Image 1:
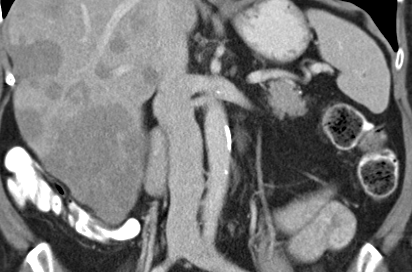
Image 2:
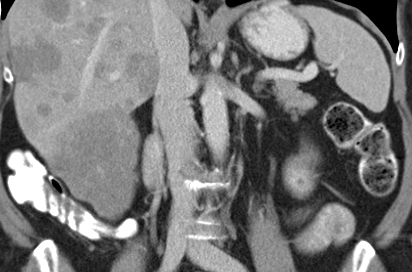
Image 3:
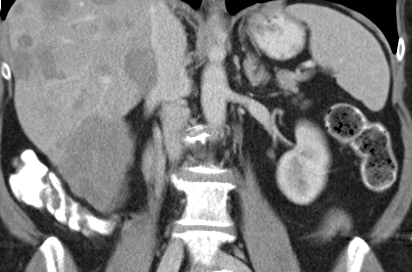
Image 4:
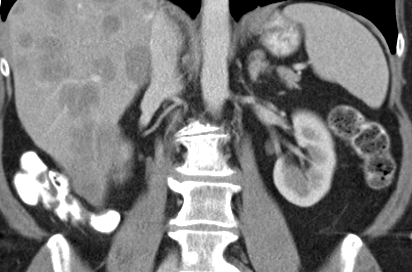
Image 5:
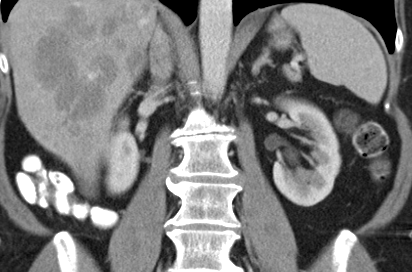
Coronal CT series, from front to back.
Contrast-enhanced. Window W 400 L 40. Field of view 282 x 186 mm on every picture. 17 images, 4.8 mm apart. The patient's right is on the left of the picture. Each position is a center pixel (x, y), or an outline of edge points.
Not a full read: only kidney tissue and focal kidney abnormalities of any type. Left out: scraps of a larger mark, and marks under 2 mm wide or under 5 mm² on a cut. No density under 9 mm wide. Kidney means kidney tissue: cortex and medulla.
Left kidney: first seen on image 2. Right kidney: first seen on image 5. Images 1 to 5: no focal lesion recorded.
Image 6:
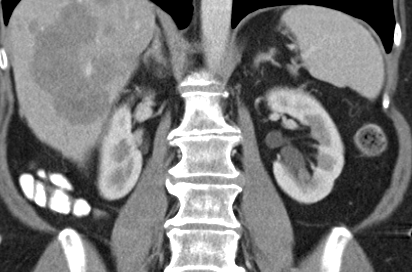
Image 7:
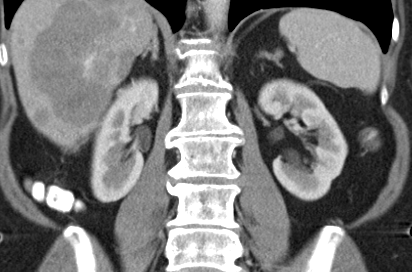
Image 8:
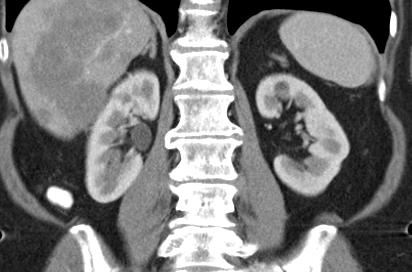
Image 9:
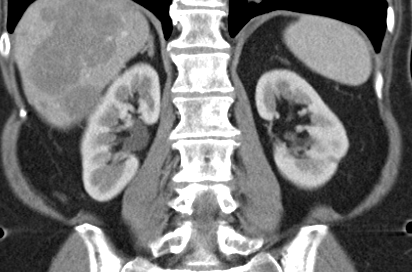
On image 7, right kidney center (124, 141) and left kidney center (303, 140). Images 6 to 9: no focal lesion recorded.
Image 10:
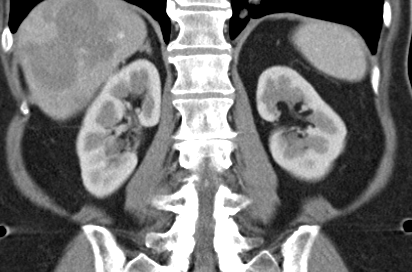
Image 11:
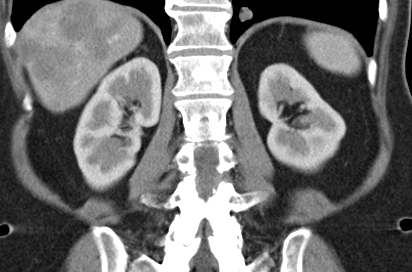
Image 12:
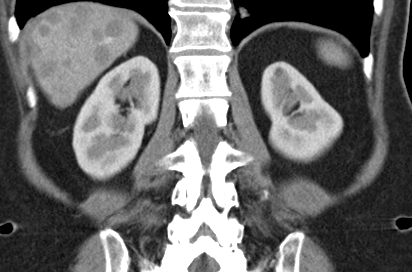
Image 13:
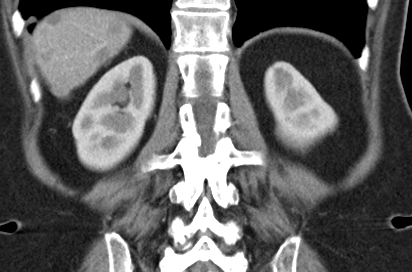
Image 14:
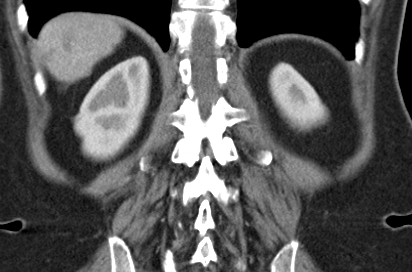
Image 14: right kidney center (112, 107) and left kidney center (298, 94). Images 10 to 14: no focal lesion recorded.
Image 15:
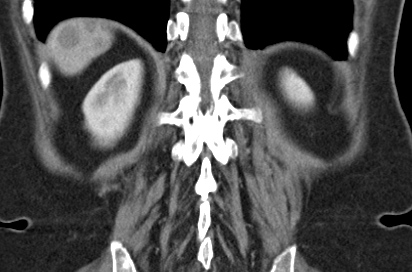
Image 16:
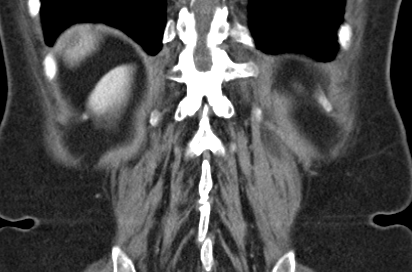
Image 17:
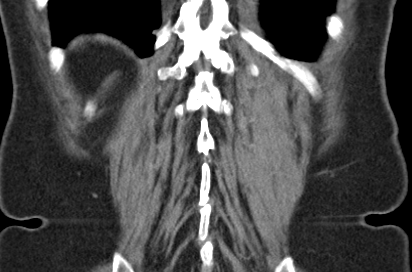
On image 16, right kidney center (109, 90). No focal lesion is marked on images 15 to 17. Left kidney: last seen on image 15. Right kidney: last seen on image 16.
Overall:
The right kidney measures about 11 cm from pole to pole (tissue volume about 120 mL), with no marked focal lesions.
Left kidney: about 11 cm long, about 120 mL of kidney tissue, no marked focal lesions.